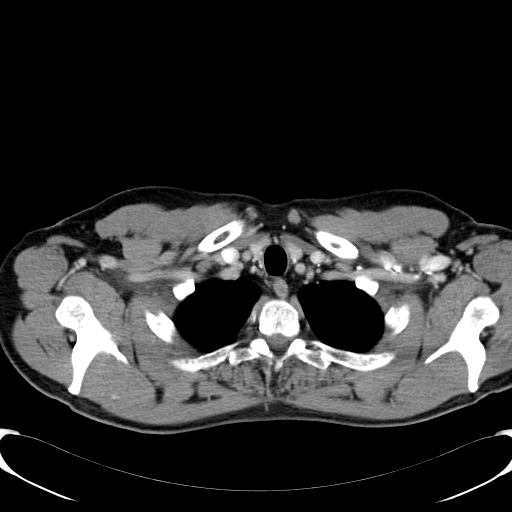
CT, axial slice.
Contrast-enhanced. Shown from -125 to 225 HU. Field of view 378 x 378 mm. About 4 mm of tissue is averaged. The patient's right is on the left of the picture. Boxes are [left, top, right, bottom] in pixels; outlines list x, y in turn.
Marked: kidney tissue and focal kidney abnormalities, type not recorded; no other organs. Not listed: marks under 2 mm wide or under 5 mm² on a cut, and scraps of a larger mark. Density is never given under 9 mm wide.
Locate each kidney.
No kidney is on this slice, which lies about 27 cm above the level of the kidney.
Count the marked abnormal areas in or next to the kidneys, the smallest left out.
None.